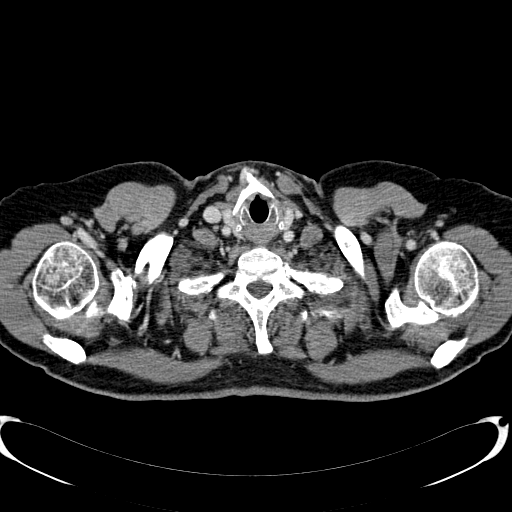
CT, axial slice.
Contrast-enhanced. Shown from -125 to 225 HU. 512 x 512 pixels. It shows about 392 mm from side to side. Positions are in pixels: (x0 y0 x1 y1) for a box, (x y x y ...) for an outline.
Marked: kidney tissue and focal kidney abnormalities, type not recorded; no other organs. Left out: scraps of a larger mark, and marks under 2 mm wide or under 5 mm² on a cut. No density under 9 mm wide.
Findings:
No kidney is on this slice, which lies about 27 cm above the level of the kidneys.